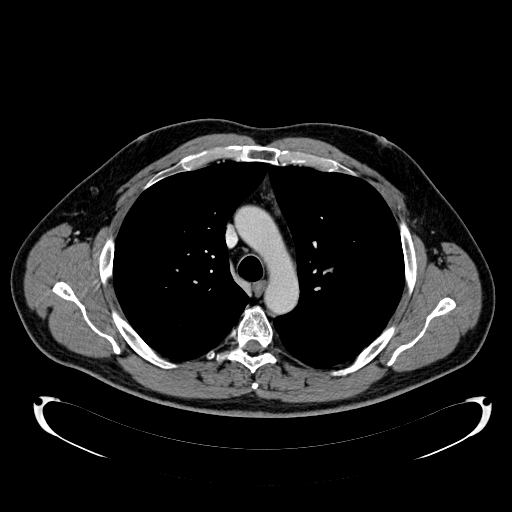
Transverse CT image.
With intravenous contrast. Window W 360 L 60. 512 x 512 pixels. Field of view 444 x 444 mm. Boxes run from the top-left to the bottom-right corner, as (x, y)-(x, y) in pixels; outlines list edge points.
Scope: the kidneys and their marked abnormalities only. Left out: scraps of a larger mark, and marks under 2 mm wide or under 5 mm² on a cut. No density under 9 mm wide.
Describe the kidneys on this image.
The slice lies above the level of the kidneys, by roughly 21 cm; no kidney tissue is cut.